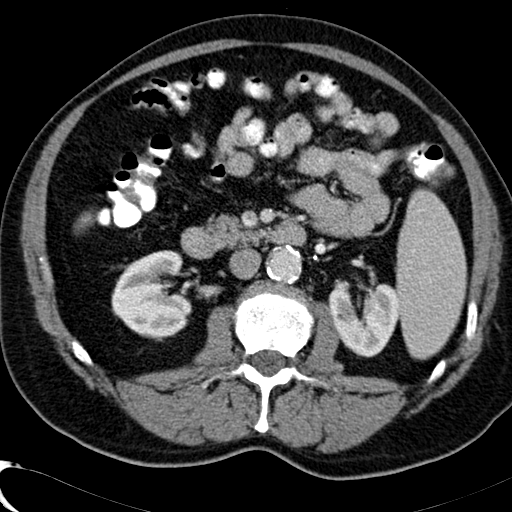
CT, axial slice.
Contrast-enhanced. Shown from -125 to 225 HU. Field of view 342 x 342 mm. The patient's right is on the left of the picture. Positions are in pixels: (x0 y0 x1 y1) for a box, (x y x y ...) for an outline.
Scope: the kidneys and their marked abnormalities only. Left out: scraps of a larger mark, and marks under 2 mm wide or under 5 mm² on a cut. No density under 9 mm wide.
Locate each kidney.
Right kidney tissue: (110 249 192 340); the slice crosses its middle third. Left kidney tissue: (327 282 401 358), at the level of its middle third.
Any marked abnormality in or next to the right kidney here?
No. No focal abnormality is recorded in the right kidney on this cut.
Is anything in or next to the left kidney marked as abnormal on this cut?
No. The left kidney shows no marked focal abnormality here.